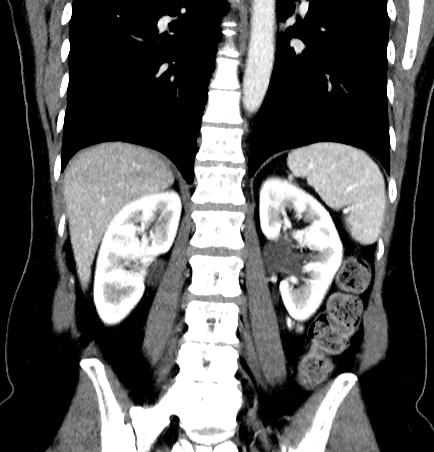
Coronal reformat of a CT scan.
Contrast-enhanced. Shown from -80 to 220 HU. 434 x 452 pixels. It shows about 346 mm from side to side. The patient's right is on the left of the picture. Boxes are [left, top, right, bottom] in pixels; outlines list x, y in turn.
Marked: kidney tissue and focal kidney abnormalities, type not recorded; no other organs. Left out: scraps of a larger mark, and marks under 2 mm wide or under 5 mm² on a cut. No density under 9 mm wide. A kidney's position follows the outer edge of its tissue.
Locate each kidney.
Right kidney [92, 190, 184, 327]. The left renal parenchyma is at [257, 177, 345, 322].
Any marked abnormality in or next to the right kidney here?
No. The right kidney shows no marked abnormality here.
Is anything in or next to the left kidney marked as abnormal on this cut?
No. The left kidney shows no marked abnormality here.